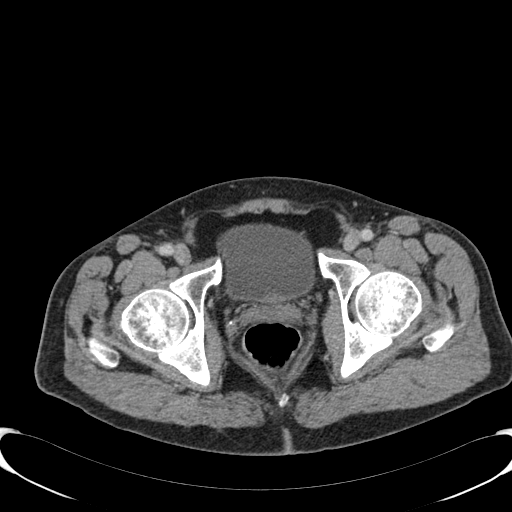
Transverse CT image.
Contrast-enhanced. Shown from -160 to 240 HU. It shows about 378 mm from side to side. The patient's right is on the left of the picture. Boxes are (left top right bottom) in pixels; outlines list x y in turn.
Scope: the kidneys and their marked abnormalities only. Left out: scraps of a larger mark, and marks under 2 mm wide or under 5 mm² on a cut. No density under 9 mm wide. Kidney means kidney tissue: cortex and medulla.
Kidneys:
The slice lies below the level of the kidney, by roughly 15 cm; no kidney tissue is cut.